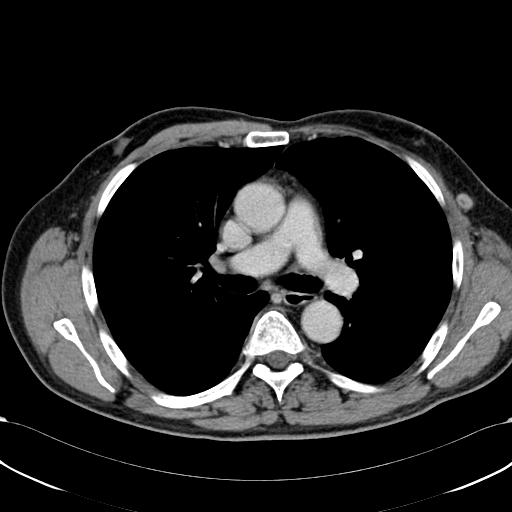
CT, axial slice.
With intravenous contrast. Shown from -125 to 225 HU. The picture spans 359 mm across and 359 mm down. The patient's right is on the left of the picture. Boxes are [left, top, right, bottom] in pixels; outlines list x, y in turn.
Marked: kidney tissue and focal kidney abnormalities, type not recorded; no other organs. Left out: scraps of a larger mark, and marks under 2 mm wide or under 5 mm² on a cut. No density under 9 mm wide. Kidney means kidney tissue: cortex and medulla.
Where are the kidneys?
The slice lies above the level of the kidneys, by about 18 cm; no kidney tissue is cut.
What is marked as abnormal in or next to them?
None.